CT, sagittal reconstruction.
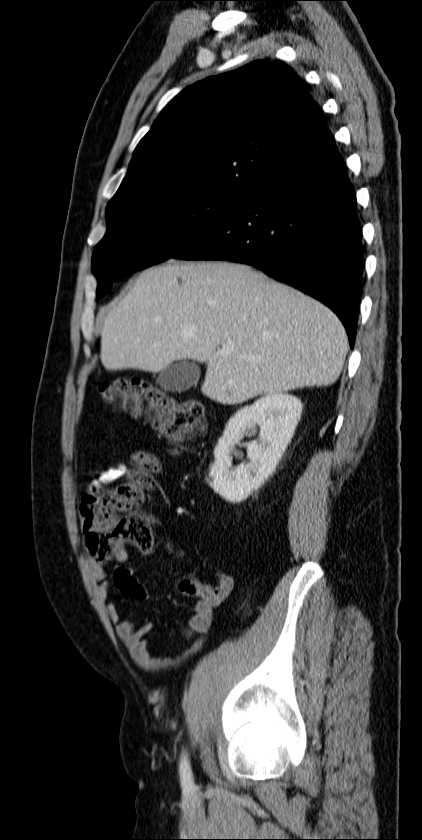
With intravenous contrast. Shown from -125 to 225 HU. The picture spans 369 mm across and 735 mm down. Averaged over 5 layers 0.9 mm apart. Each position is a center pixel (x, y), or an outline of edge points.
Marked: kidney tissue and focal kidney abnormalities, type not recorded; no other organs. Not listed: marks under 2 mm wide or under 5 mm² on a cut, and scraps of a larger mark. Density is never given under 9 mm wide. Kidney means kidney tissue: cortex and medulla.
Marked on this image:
Right kidney tissue: outline (268, 395) (295, 396) (301, 402) (301, 415) (296, 424) (292, 438) (273, 472) (261, 485) (254, 489) (244, 499) (242, 499) (239, 502) (230, 502) (217, 493) (212, 486) (215, 478) (210, 474) (215, 459) (214, 451) (216, 444) (222, 436) (226, 425) (238, 410) (246, 406) (250, 406) (256, 400).
The right kidney has a lesion of 9 x 8 mm, anterior lower pole, at center (210, 479). The right kidney has a lesion of 7 x 6 mm, at center (252, 474).
Summary: two marked lesions.